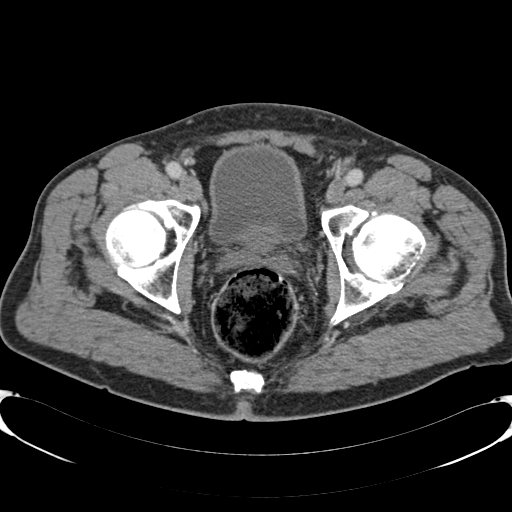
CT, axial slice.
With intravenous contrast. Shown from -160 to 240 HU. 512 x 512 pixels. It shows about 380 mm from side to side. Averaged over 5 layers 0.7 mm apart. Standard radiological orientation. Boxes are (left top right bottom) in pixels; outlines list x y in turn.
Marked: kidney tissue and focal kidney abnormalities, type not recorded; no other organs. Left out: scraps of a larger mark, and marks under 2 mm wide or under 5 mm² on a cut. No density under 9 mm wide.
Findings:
This slice is roughly 15 cm below the level of the kidneys and shows no kidney.